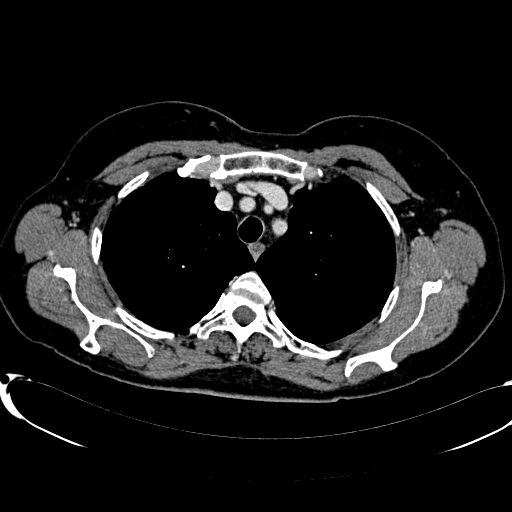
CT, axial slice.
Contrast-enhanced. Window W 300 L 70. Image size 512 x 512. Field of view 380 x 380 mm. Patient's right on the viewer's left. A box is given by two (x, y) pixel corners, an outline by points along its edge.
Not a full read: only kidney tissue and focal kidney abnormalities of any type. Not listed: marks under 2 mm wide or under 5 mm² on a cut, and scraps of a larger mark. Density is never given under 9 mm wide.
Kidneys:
The slice lies above the level of the kidneys, by about 24 cm; no kidney tissue is cut.